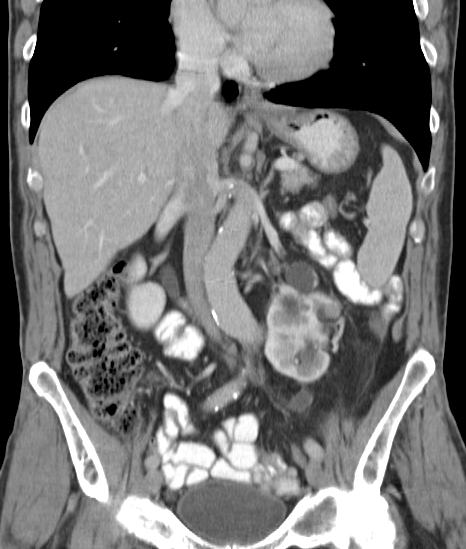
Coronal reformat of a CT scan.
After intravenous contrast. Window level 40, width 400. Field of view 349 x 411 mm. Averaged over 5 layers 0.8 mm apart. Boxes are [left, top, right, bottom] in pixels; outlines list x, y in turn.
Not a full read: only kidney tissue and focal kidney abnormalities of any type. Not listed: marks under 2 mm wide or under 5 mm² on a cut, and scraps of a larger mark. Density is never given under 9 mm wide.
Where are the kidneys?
Right kidney tissue: in two parts, outline [136, 257, 141, 257, 143, 259, 146, 271, 142, 280, 139, 281, 138, 283, 133, 283, 130, 280, 130, 276, 128, 274, 128, 267, 134, 261] and outline [146, 283, 158, 285, 163, 290, 164, 306, 161, 314, 156, 321, 148, 328, 142, 329, 139, 328, 131, 320, 128, 308, 128, 299, 130, 297, 131, 289, 135, 284, 139, 285]. Left kidney tissue: [263, 278, 342, 385].
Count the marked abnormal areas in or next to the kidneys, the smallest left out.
None to list on this cut.
The right kidney shows no marked focal lesion here.